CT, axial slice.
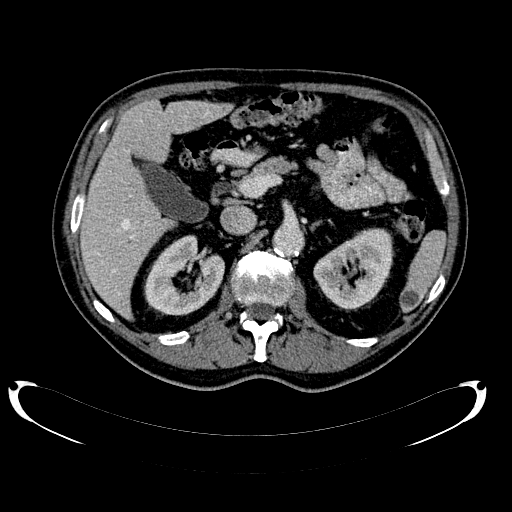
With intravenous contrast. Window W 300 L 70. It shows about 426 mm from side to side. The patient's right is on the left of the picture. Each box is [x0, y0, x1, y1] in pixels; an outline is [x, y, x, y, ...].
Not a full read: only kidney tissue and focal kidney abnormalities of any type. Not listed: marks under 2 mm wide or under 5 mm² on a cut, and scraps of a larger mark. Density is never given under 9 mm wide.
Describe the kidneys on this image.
Right kidney tissue: [143, 234, 227, 317]. The left renal parenchyma is at [312, 227, 395, 311].
The right kidney shows no marked lesion here.